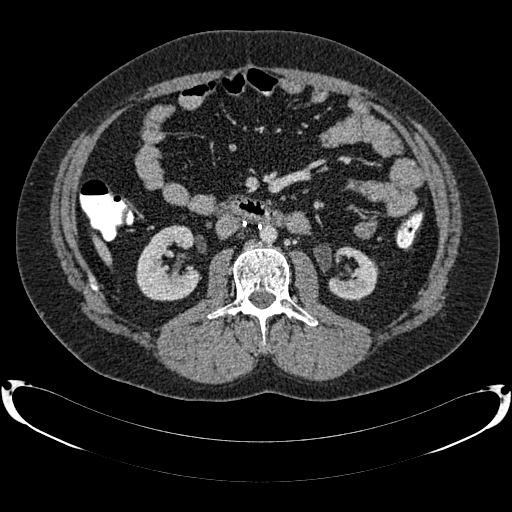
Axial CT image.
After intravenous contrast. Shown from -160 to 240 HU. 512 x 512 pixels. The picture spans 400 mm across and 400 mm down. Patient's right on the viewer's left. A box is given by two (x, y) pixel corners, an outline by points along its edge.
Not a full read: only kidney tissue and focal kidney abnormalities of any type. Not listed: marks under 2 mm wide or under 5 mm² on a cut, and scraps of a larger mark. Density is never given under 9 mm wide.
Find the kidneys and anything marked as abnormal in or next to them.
Right kidney (135, 224)-(199, 303). Left kidney tissue: (327, 245)-(380, 302).
No focal abnormality is marked in either kidney on this image.